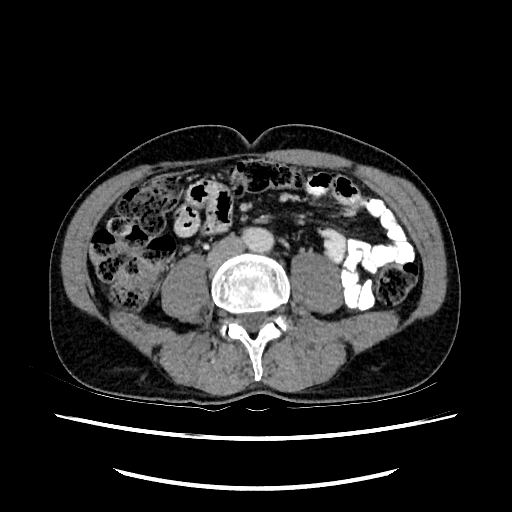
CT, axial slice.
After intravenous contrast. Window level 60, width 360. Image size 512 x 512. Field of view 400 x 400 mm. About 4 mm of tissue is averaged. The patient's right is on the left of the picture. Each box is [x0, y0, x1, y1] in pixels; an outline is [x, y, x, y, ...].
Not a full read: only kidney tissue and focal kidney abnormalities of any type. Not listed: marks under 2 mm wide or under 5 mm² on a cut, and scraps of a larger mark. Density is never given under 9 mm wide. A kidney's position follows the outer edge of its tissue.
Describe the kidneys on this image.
The slice lies below the level of the kidneys, by roughly 3 cm; no kidney tissue is cut.